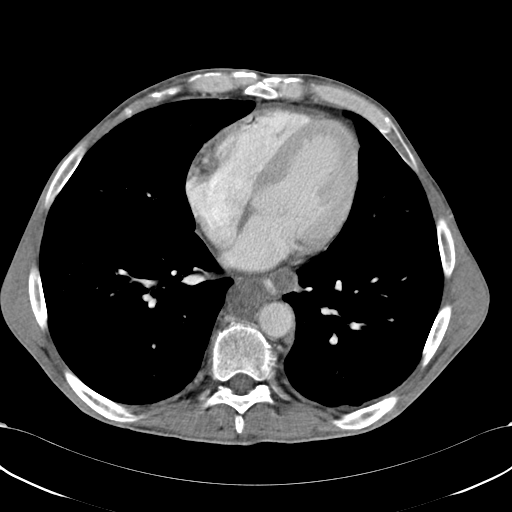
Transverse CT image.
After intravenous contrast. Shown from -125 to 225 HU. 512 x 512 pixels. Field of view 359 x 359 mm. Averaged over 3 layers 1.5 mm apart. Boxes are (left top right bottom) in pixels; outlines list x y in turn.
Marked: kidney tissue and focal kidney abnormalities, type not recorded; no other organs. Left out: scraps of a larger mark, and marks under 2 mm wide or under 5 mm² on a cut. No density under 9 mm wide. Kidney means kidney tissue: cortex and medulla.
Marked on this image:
No kidney is on this slice, which lies roughly 13 cm above the level of the kidney.